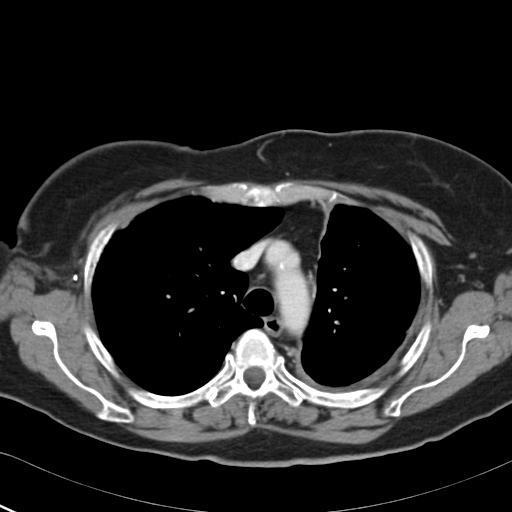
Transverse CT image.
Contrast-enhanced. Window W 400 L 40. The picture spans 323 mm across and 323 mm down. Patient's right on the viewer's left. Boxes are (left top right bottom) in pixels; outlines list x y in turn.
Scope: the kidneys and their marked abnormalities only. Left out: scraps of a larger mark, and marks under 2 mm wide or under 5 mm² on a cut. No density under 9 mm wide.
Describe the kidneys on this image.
No kidney is on this slice, which lies about 19 cm above the level of the kidneys.